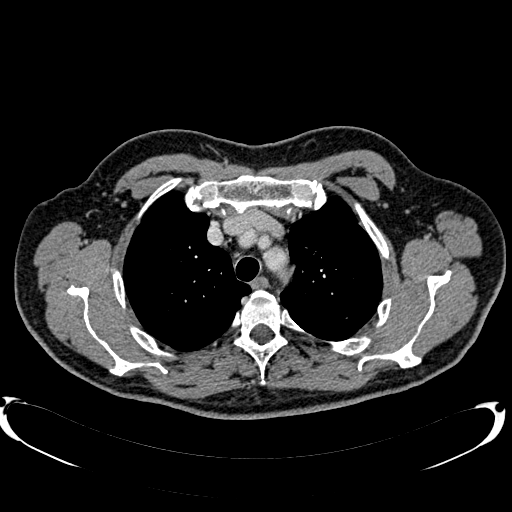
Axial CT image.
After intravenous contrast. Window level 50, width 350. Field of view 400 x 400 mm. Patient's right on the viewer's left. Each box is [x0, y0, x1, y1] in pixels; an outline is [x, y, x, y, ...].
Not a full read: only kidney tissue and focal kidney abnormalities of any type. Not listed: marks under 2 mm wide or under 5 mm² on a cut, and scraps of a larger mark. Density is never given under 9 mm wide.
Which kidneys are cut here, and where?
This slice is about 19 cm above the level of the kidneys and shows no kidney.
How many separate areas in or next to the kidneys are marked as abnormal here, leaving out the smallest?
None.